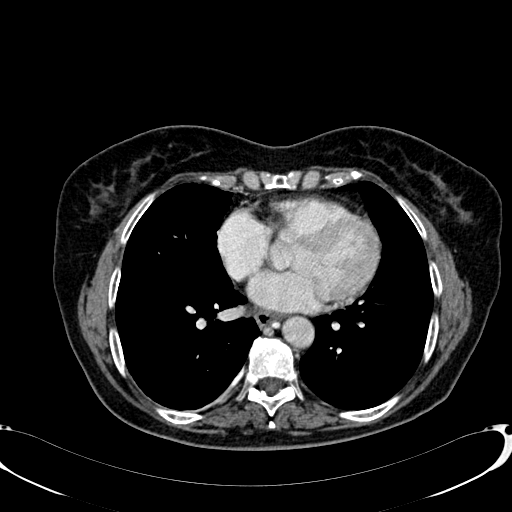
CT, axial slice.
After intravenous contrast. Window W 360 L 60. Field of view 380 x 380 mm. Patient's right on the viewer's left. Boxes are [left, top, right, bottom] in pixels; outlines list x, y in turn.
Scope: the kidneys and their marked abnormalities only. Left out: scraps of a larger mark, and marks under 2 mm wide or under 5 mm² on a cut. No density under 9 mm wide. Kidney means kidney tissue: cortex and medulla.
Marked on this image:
The slice lies above the level of the kidneys, by roughly 9 cm; no kidney tissue is cut.